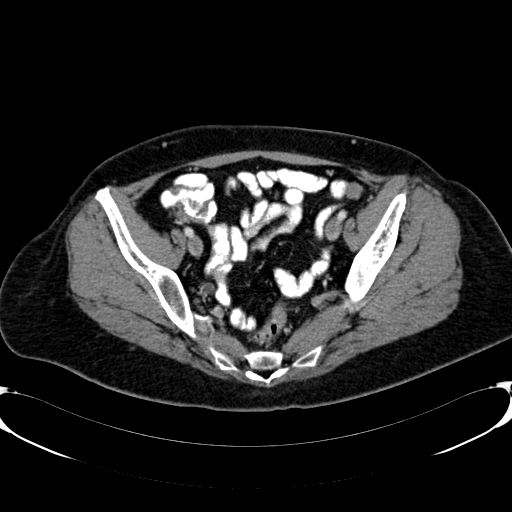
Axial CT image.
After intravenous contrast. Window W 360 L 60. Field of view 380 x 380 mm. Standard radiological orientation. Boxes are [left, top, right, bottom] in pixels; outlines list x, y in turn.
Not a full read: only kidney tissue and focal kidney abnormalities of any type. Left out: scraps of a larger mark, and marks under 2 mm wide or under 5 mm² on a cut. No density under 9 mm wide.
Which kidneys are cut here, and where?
No kidney is on this slice, which lies roughly 9 cm below the level of the kidney.
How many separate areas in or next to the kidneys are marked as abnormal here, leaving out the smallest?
None.